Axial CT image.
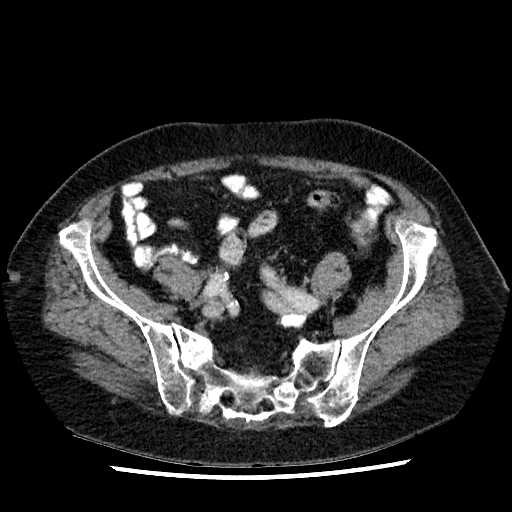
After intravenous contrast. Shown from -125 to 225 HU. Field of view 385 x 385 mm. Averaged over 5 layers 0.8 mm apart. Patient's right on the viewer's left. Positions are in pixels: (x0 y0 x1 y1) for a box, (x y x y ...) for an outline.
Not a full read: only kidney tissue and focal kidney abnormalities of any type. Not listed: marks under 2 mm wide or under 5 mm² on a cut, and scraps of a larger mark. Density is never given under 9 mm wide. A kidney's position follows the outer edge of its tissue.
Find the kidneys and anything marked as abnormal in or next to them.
No kidney is on this slice, which lies roughly 8 cm below the level of the kidneys.